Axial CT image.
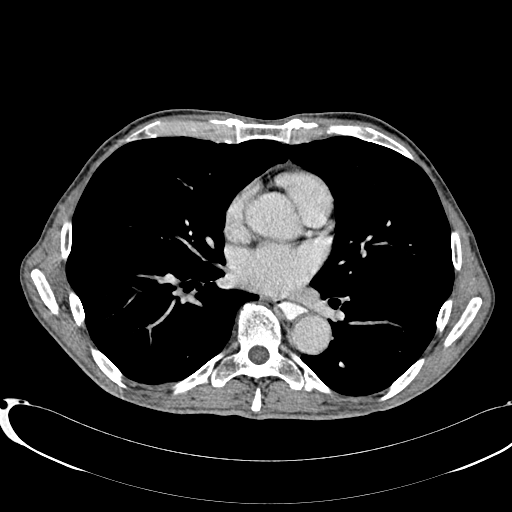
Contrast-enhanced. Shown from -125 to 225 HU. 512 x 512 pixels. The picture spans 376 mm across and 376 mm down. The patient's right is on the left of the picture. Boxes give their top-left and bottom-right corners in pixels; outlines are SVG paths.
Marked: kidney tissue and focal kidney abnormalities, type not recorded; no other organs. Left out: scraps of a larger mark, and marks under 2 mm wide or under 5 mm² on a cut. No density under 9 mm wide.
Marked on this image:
This slice is roughly 11 cm above the level of the kidneys and shows no kidney.